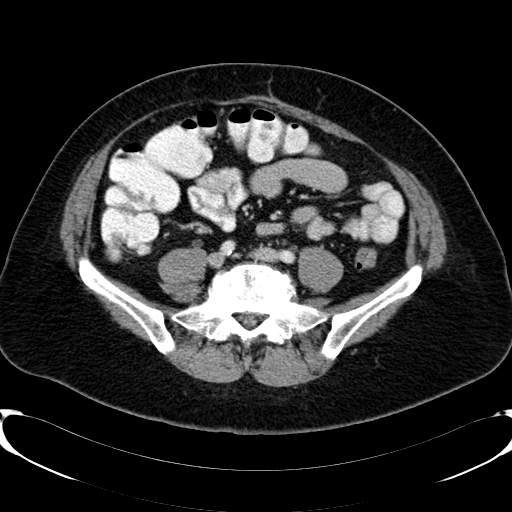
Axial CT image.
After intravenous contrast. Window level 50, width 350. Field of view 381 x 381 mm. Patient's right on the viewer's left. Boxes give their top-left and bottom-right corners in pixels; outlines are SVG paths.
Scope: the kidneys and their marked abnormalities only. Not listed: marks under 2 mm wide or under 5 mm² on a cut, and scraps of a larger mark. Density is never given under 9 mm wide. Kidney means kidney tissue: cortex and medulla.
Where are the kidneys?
This slice is roughly 4 cm below the level of the kidneys and shows no kidney.
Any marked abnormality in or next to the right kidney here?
No.
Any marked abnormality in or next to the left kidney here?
No.